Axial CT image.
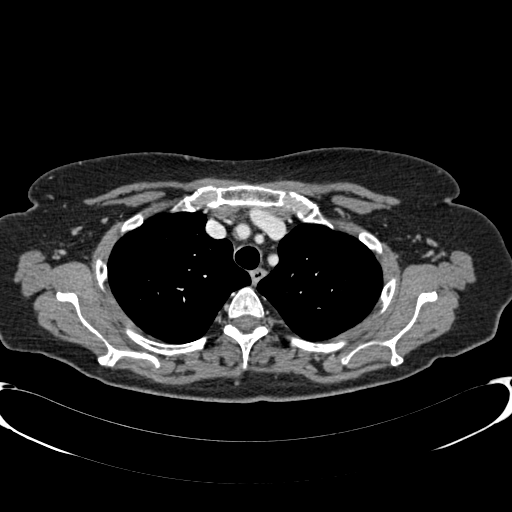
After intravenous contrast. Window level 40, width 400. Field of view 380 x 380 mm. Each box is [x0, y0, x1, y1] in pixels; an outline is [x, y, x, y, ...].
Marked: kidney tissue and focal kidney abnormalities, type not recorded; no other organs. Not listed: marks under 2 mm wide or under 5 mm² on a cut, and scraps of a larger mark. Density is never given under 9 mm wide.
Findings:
No kidney is on this slice, which lies about 22 cm above the level of the kidney.